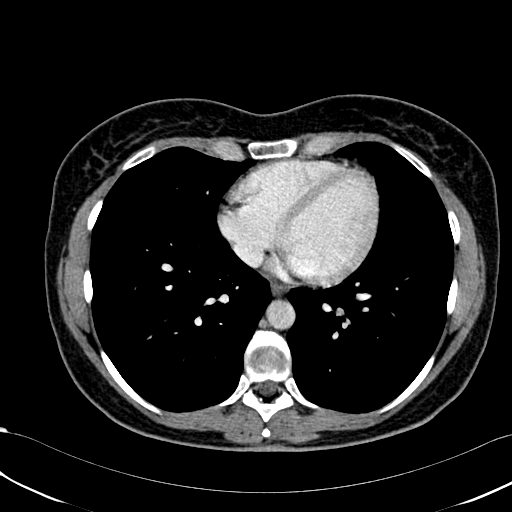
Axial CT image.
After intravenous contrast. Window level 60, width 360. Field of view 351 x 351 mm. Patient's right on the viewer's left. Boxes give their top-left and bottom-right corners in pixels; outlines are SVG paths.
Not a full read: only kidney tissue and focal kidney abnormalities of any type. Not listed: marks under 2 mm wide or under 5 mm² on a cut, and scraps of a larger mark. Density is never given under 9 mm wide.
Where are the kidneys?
This slice is roughly 7 cm above the level of the kidneys and shows no kidney.
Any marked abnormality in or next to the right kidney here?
No.
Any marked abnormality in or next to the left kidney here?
No.